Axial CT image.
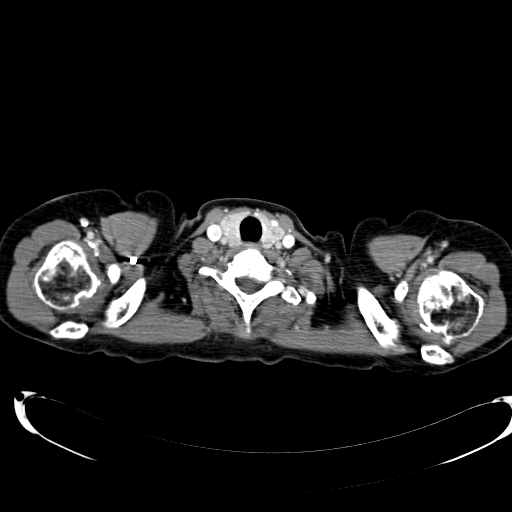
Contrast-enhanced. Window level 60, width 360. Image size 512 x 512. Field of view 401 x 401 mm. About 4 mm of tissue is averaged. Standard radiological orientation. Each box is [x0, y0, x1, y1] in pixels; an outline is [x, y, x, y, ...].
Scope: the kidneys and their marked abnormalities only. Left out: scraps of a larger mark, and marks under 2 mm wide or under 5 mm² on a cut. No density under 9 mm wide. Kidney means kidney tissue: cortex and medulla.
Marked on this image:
The slice lies above the level of the kidneys, by about 30 cm; no kidney tissue is cut.